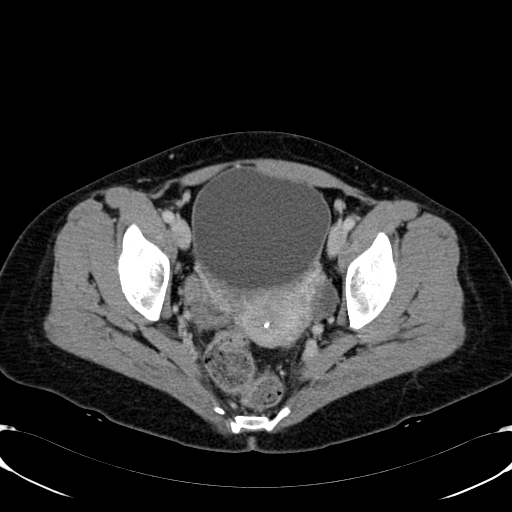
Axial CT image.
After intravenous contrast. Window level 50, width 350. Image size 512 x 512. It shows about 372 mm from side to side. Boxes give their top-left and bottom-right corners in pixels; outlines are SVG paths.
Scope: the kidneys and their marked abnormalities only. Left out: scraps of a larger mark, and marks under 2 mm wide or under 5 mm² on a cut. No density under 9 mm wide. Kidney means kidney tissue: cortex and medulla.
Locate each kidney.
The slice lies below the level of the kidneys, by about 12 cm; no kidney tissue is cut.
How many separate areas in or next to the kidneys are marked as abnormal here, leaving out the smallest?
None.